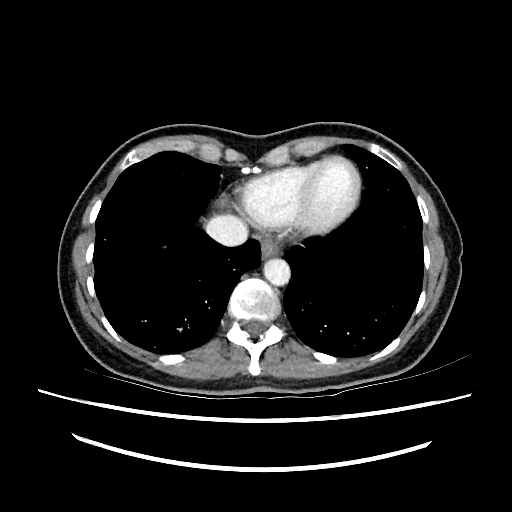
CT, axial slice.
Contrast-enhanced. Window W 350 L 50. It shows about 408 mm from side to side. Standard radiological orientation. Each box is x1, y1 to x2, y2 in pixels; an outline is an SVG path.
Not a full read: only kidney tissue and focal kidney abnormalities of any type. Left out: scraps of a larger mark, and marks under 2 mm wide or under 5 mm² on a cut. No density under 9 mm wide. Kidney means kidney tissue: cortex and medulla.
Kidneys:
The slice lies above the level of the kidneys, by roughly 3 cm; no kidney tissue is cut.